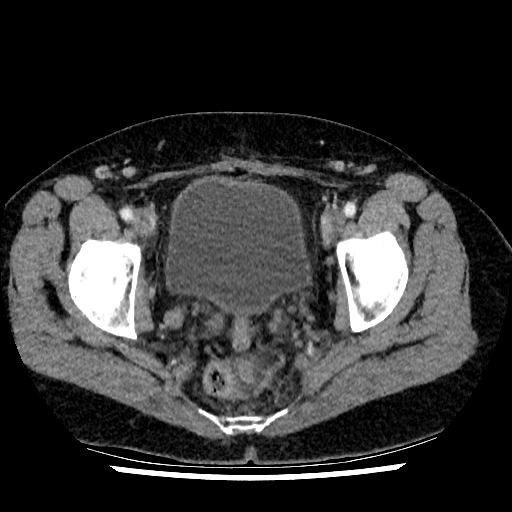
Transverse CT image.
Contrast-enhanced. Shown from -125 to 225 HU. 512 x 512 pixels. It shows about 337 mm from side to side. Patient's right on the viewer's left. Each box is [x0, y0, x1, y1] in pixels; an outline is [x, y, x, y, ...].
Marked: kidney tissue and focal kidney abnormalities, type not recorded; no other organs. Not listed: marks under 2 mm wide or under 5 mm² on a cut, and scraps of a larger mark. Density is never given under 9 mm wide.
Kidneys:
No kidney is on this slice, which lies roughly 15 cm below the level of the kidneys.